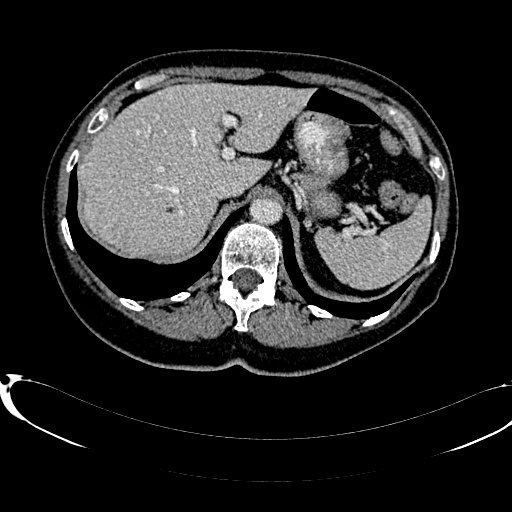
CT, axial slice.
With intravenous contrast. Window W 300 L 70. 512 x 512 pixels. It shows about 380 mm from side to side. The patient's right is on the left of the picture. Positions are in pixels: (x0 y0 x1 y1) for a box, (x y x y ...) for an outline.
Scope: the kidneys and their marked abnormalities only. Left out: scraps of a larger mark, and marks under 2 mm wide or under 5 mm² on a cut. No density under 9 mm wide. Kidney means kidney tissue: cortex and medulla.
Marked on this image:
No kidney is on this slice, which lies less than 3 cm above the level of the kidneys.